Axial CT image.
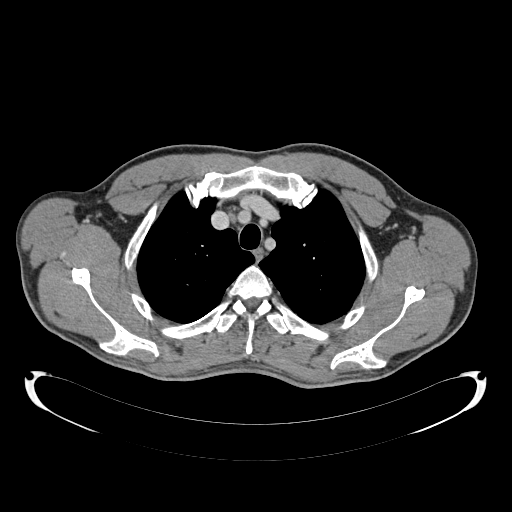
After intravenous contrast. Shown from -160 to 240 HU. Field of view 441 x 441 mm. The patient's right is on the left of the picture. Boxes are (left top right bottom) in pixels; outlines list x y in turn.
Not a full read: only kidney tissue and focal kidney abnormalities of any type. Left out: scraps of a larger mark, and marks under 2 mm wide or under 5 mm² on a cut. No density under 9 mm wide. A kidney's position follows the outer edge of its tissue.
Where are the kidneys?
This slice is about 24 cm above the level of the kidneys and shows no kidney.
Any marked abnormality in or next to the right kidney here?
No.
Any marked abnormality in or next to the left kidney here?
No.